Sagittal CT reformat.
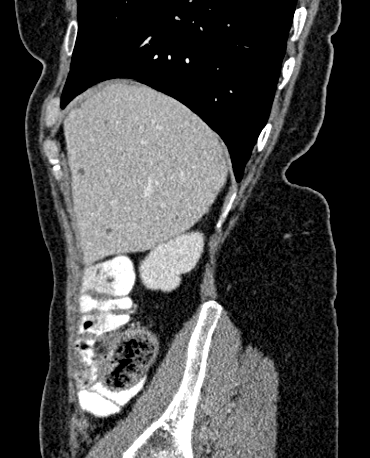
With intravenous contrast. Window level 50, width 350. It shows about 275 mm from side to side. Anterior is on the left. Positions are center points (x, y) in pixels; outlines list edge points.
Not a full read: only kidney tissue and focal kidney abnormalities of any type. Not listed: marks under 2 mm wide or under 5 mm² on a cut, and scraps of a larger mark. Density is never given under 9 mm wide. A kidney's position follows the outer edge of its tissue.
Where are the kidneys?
Right kidney tissue: outline (189, 234) (198, 234) (203, 238) (203, 250) (193, 269) (187, 273) (182, 274) (177, 285) (171, 289) (164, 290) (148, 288) (142, 279) (141, 266) (151, 251) (160, 244) (166, 243) (178, 236).
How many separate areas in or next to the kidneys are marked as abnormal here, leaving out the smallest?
None.
The right kidney shows no marked abnormality here.